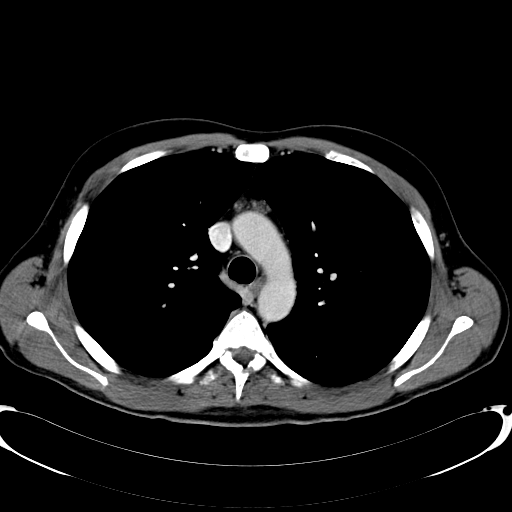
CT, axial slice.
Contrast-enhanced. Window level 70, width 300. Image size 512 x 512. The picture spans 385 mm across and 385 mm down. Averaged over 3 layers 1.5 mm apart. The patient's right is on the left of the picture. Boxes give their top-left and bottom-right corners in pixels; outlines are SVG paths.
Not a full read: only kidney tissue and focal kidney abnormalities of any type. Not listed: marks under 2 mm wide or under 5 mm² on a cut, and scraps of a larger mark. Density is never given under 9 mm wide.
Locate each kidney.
This slice is about 21 cm above the level of the kidneys and shows no kidney.
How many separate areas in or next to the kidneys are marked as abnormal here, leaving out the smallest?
None.